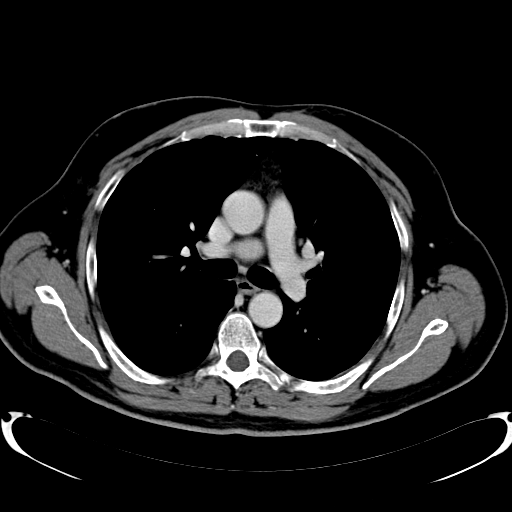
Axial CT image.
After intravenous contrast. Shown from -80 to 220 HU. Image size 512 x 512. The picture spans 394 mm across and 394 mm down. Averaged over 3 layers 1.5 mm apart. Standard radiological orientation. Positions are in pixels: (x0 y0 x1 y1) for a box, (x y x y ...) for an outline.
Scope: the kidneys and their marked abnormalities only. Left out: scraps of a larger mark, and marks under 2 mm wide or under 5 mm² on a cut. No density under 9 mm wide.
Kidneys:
This slice is about 16 cm above the level of the kidneys and shows no kidney.